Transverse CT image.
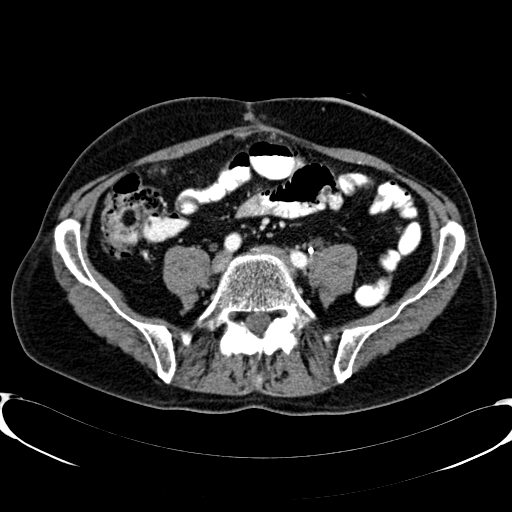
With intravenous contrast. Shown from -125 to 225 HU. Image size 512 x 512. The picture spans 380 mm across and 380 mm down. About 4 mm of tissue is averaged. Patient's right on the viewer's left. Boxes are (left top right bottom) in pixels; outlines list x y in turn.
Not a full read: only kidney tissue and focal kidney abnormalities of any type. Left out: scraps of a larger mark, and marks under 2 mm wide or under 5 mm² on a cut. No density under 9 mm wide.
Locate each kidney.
The slice lies below the level of the kidneys, by roughly 7 cm; no kidney tissue is cut.
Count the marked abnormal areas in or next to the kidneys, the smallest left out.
None.